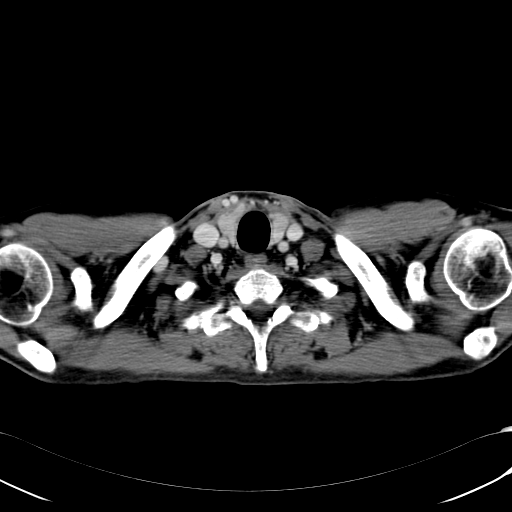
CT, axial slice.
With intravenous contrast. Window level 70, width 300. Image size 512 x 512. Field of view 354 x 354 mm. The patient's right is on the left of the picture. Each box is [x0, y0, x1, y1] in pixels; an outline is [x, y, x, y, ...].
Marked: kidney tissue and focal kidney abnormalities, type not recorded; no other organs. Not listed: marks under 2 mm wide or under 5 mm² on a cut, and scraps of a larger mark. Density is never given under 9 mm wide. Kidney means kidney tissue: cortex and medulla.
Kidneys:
The slice lies above the level of the kidneys, by roughly 30 cm; no kidney tissue is cut.